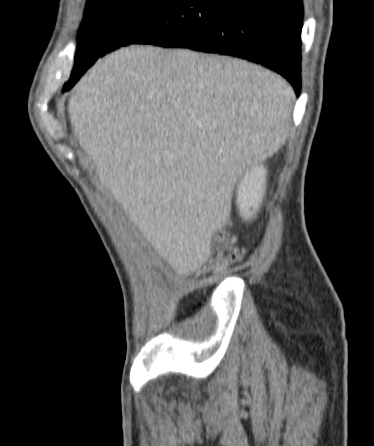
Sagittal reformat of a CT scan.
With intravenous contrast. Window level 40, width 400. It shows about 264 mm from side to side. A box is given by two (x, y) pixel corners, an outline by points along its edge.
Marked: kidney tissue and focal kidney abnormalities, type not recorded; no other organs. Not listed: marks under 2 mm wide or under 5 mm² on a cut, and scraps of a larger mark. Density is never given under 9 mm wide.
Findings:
Right kidney tissue: outline (247, 168) (265, 168) (266, 179) (264, 197) (262, 199) (262, 203) (259, 205) (258, 214) (255, 216) (255, 218) (249, 221) (241, 216) (240, 211) (235, 203) (234, 196) (241, 184) (242, 178).
No focal abnormality is marked in the right kidney on this image.